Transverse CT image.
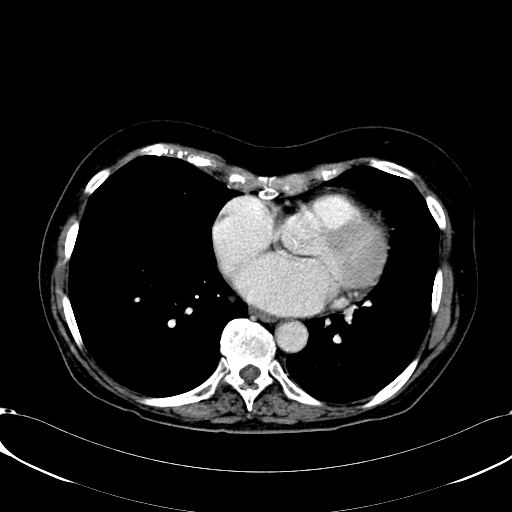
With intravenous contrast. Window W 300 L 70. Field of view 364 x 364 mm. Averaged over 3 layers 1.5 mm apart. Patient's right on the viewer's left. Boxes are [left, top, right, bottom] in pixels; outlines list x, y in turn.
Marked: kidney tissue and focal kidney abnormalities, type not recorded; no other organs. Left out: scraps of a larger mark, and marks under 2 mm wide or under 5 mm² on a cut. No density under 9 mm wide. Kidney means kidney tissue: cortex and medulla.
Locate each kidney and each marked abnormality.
The slice lies above the level of the kidneys, by about 12 cm; no kidney tissue is cut.